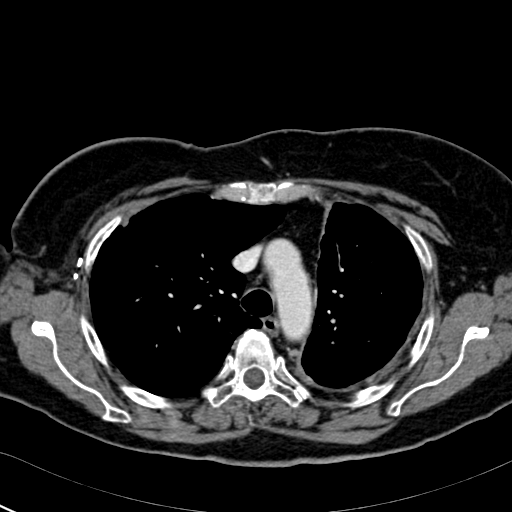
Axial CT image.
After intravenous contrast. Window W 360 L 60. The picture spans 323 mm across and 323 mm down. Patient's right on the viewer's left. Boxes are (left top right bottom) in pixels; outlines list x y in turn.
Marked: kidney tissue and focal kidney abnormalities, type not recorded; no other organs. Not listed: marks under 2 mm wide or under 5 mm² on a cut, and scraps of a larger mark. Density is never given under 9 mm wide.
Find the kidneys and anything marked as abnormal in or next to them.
The slice lies above the level of the kidneys, by about 19 cm; no kidney tissue is cut.